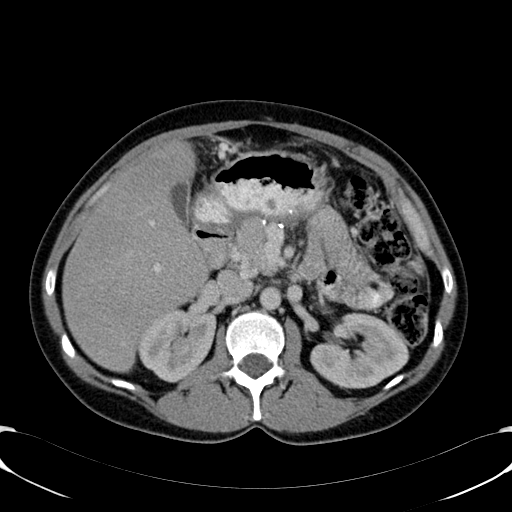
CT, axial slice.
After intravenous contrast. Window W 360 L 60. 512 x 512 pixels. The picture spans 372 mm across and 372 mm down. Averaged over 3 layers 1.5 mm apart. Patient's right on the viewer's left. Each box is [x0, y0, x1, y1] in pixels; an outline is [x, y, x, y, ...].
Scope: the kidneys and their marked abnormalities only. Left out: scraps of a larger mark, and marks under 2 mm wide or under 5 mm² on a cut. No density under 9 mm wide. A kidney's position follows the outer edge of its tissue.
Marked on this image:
Right kidney tissue: outline [173, 309, 180, 309, 186, 313, 205, 313, 208, 315, 213, 315, 216, 319, 216, 330, 212, 347, 198, 367, 182, 380, 175, 382, 166, 382, 158, 378, 151, 370, 147, 369, 144, 366, 140, 353, 140, 343, 144, 334, 153, 323, 161, 316, 163, 316]. Left kidney tissue: outline [351, 313, 372, 315, 388, 323, 401, 333, 406, 348, 409, 351, 409, 357, 406, 364, 399, 371, 386, 377, 376, 385, 371, 387, 346, 388, 339, 386, 323, 377, 311, 363, 310, 351, 318, 344, 334, 344, 341, 348, 345, 348, 349, 352, 349, 355, 354, 359, 356, 359, 360, 356, 363, 352, 362, 343, 366, 338, 356, 331, 350, 331, 348, 328, 342, 326, 341, 324, 342, 319], at the level of its interpolar region.
No focal lesion is recorded in either kidney on this cut.